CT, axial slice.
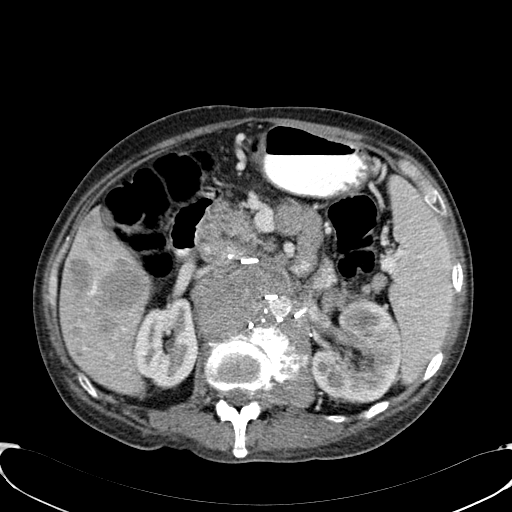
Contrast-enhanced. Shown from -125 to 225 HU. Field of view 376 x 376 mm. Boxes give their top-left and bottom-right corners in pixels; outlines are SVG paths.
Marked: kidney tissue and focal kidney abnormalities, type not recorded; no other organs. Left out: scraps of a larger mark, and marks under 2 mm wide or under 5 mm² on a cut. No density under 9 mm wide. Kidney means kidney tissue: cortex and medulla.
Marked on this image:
Right kidney tissue: outline M180 300L187 301L189 305L193 325V332L197 340V356L190 373L184 379H182L174 386H161L140 372L136 361V341L140 327L149 313L152 311H163L167 309L170 305Z. Left kidney tissue: outline M355 303H375L377 305L382 306L388 313L390 319L395 323L399 334L401 356L400 364L396 371L395 377L389 388L378 398L372 401L349 400L339 395L335 396L329 393L328 391L324 390L317 383L313 375L312 361L317 353L320 352H327L336 355L338 357L339 363L342 366L338 367L342 369H349L358 372L361 370L371 368L372 363L374 361L373 354L367 348L361 347L359 342L349 334L344 332L341 326V314L344 309Z; the slice crosses its interpolar region.
No focal abnormality is recorded in either kidney on this cut.